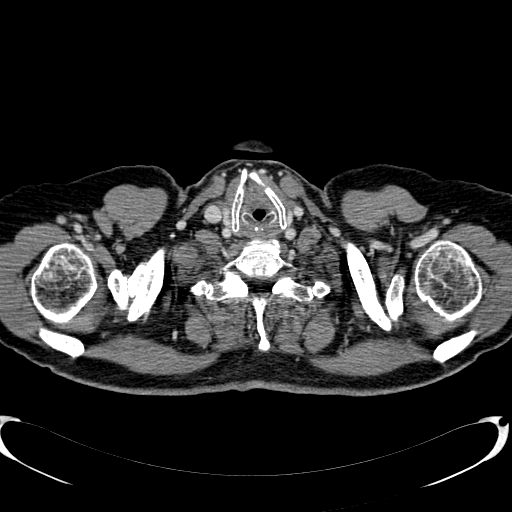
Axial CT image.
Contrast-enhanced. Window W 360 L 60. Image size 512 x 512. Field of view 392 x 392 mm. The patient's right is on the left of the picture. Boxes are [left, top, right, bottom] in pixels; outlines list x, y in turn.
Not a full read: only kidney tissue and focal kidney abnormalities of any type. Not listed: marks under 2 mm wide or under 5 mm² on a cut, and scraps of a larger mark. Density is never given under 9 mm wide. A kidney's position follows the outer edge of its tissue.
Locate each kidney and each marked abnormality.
This slice is about 28 cm above the level of the kidneys and shows no kidney.